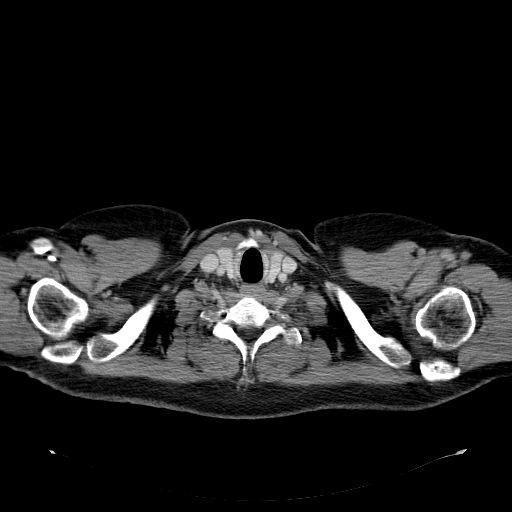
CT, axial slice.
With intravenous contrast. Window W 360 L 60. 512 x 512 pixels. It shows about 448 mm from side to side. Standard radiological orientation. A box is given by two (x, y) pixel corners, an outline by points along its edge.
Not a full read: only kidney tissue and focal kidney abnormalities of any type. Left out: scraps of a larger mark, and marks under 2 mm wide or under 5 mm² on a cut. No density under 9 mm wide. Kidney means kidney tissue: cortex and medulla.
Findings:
No kidney is on this slice, which lies about 30 cm above the level of the kidneys.